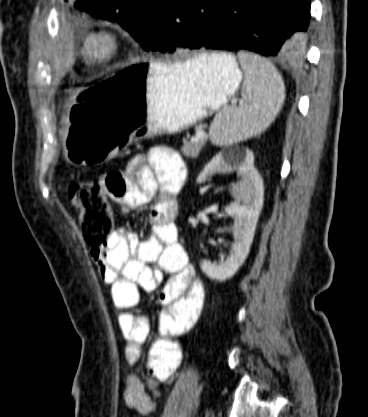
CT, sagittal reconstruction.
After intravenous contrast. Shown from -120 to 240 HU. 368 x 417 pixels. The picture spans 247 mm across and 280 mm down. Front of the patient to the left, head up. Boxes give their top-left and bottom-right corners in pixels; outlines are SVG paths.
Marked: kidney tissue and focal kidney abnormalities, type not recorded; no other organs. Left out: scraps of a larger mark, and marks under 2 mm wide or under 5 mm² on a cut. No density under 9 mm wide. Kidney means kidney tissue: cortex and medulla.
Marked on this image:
Left kidney tissue: outline M246 148H249L254 155L255 166L261 175L264 184V199L261 214L259 216L254 237L250 245L247 257L234 275L223 281H217L215 279H211L204 274L201 270V262L219 261L228 253L231 248V243L234 238L232 234V220L226 214V210L234 198L232 196V188L240 179V178L235 172H233L231 174H215L205 183H199L198 177L204 168L209 164L210 161L220 153L228 165L232 167H237L241 165L246 155Z.
18 x 17 mm lesion of the left kidney, upper pole, at x1=219 y1=144 x2=247 y2=168; mean about 0 HU, hypodense to the adjacent parenchyma (105 HU).